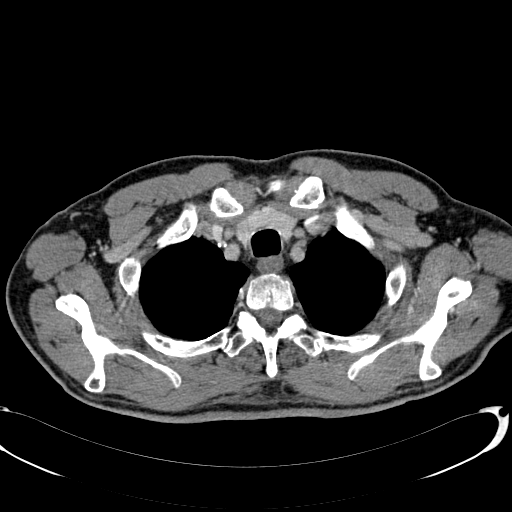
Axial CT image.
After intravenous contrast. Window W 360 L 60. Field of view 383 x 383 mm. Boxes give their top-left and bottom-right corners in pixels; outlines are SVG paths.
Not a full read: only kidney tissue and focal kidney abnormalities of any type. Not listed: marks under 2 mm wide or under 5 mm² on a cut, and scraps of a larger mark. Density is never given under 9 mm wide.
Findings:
This slice is roughly 28 cm above the level of the kidneys and shows no kidney.